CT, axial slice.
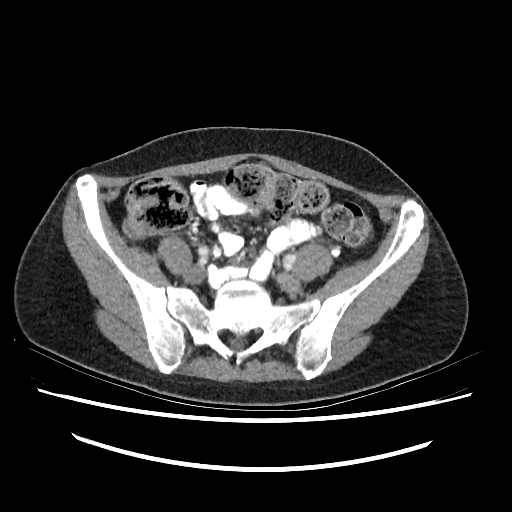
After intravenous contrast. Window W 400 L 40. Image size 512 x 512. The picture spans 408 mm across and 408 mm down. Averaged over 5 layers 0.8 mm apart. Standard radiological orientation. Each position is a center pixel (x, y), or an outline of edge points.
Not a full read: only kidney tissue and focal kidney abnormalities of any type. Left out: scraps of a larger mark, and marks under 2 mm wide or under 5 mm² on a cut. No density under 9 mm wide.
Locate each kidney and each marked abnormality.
No kidney is on this slice, which lies roughly 8 cm below the level of the kidneys.